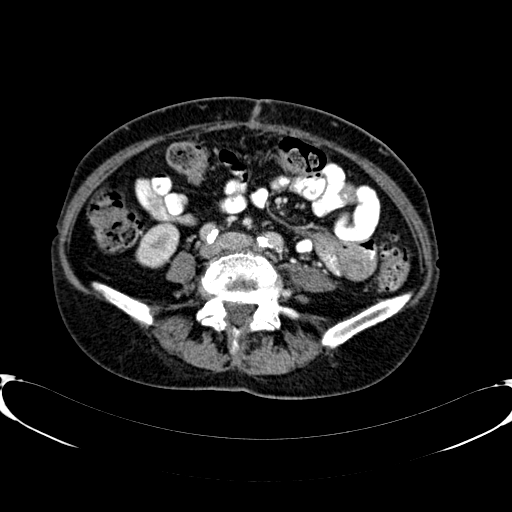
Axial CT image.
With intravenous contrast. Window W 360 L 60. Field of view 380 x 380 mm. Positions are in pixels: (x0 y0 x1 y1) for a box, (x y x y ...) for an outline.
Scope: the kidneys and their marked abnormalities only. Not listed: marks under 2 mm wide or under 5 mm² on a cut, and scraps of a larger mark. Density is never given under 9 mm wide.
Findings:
Right kidney (135 222 181 269); the slice crosses its lower third. No left kidney on this image.
The right kidney shows no marked lesion here.